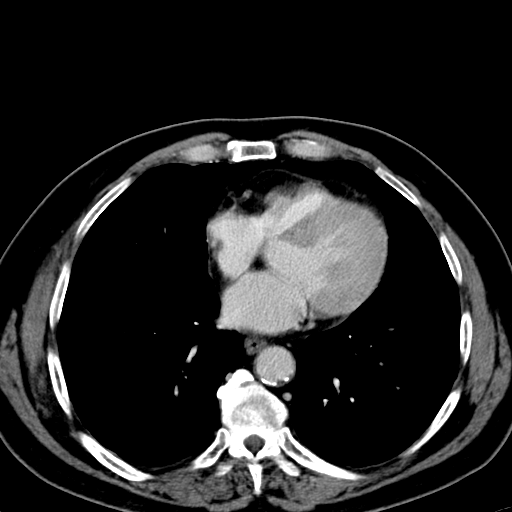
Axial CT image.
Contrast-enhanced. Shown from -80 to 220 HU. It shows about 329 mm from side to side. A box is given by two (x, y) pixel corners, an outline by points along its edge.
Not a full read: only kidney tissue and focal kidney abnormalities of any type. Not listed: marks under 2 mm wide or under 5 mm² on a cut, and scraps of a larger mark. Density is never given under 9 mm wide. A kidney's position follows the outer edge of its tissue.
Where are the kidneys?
The slice lies above the level of the kidneys, by about 8 cm; no kidney tissue is cut.
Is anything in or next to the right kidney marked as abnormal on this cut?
No.
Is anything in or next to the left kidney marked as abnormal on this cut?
No.